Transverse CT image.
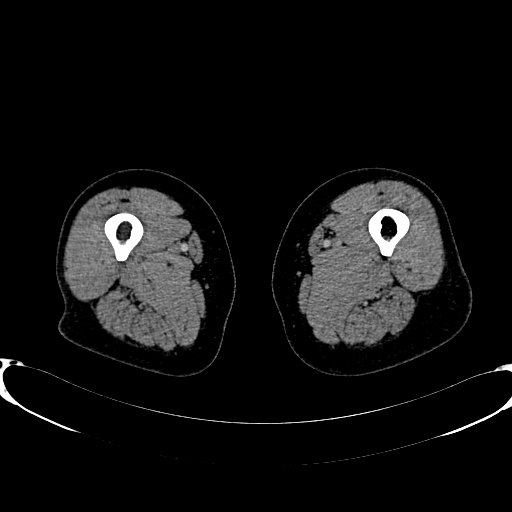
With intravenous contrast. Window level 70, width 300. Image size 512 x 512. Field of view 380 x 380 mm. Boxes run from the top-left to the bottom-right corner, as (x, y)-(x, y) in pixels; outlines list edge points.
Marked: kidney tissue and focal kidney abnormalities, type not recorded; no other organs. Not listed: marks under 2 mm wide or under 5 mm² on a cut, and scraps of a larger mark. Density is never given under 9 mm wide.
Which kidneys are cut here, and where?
This slice is roughly 34 cm below the level of the kidneys and shows no kidney.
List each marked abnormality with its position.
None.